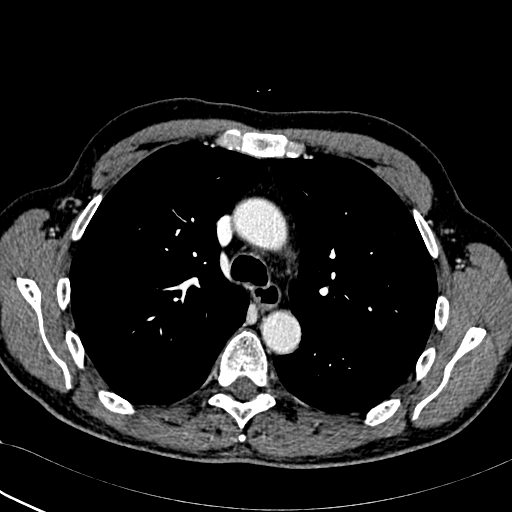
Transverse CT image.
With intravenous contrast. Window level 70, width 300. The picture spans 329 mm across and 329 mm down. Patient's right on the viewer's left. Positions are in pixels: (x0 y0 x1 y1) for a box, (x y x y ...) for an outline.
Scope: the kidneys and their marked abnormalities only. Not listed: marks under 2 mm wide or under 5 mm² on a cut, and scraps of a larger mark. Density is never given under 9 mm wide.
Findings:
No kidney is on this slice, which lies about 18 cm above the level of the kidney.